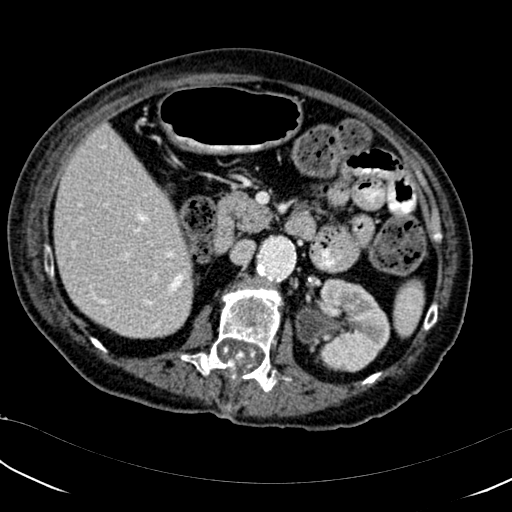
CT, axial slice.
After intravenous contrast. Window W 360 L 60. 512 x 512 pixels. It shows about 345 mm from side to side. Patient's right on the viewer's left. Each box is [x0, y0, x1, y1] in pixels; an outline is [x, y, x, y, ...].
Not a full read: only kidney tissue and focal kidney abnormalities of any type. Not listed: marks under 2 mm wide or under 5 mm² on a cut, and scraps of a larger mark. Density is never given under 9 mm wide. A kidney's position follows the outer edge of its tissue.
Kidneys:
The right renal fossa holds no kidney. The left renal parenchyma is at [319, 277, 392, 374]; the slice crosses its interpolar region.
- Abnormality of the left kidney, at [341, 294, 352, 306]; only its edge is cut here.